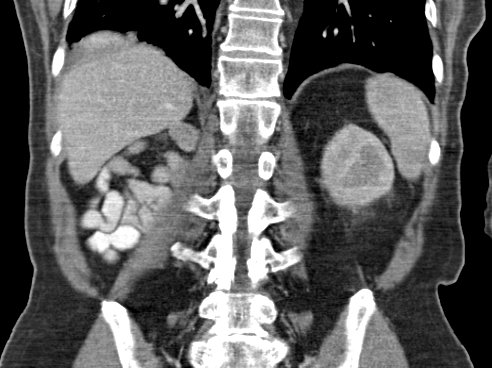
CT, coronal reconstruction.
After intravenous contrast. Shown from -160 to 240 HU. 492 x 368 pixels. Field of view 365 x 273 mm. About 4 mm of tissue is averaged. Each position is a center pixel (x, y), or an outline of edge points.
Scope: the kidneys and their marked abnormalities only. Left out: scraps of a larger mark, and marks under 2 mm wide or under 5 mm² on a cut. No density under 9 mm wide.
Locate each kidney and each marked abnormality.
The right kidney is not seen on this cut. Left kidney tissue: outline (348, 124) (356, 125) (361, 129) (376, 136) (382, 143) (391, 158) (394, 167) (394, 181) (391, 191) (377, 204) (369, 208) (350, 208) (339, 203) (330, 194) (322, 181) (322, 161) (327, 147) (333, 137).
No focal abnormality is recorded in the left kidney on this cut.